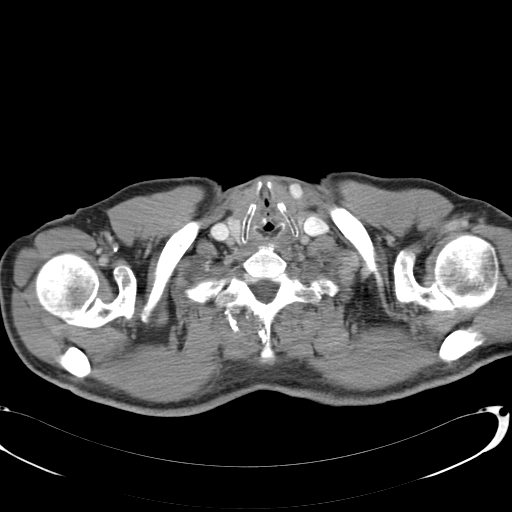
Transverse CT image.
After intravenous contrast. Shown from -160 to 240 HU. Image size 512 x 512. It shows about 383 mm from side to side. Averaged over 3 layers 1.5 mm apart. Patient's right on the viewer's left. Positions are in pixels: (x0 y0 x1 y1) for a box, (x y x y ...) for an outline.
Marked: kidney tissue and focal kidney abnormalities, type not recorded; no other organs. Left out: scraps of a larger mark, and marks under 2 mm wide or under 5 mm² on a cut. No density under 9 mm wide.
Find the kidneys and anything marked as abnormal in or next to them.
This slice is roughly 31 cm above the level of the kidneys and shows no kidney.